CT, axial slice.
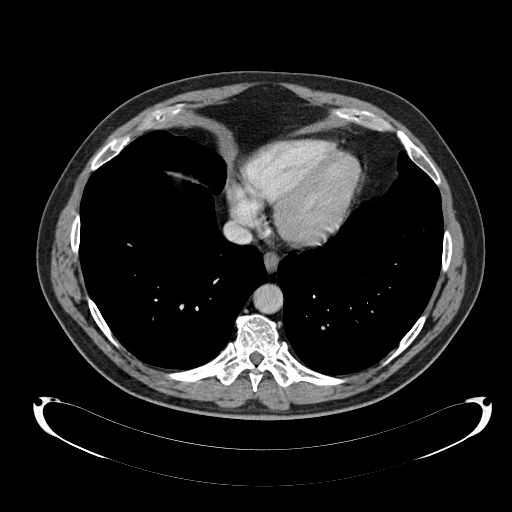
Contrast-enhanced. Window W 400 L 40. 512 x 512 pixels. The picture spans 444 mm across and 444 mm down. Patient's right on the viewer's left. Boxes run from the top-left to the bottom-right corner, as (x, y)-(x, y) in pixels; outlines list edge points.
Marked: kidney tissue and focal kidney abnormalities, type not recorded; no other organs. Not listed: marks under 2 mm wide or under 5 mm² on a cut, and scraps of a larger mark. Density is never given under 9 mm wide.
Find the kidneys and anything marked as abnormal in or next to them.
The slice lies above the level of the kidneys, by roughly 9 cm; no kidney tissue is cut.